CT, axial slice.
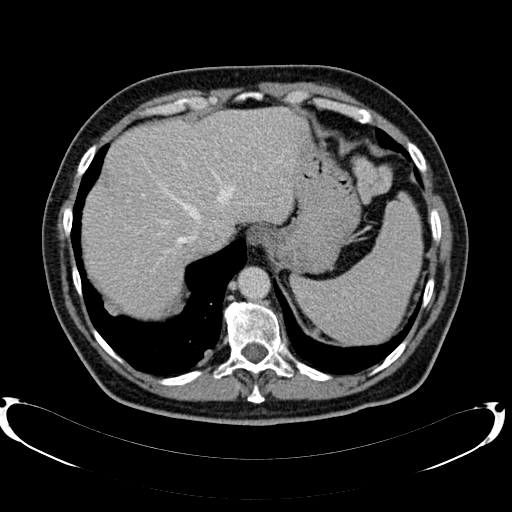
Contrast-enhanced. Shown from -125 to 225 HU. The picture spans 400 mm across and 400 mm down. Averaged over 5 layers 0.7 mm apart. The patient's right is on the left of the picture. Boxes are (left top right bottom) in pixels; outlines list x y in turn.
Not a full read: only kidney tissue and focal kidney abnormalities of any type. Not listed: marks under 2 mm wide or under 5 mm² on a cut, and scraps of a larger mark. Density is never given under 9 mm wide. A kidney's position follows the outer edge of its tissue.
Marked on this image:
The slice lies above the level of the kidneys, by less than 3 cm; no kidney tissue is cut.